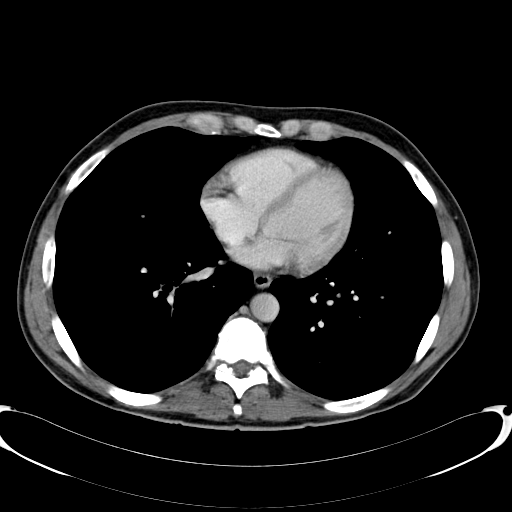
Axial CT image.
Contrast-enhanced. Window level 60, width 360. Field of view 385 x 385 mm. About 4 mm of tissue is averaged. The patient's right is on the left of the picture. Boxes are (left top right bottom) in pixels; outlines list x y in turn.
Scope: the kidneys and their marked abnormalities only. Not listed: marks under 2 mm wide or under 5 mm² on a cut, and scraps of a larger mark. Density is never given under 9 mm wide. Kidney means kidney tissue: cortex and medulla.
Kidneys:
The slice lies above the level of the kidneys, by about 11 cm; no kidney tissue is cut.